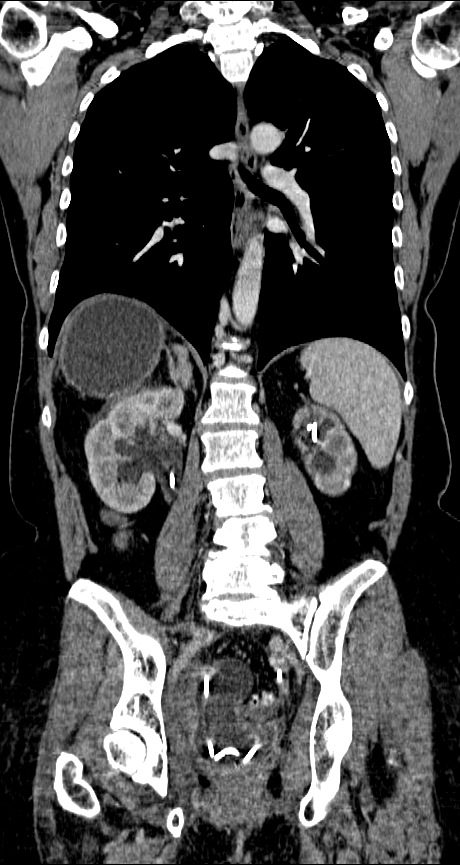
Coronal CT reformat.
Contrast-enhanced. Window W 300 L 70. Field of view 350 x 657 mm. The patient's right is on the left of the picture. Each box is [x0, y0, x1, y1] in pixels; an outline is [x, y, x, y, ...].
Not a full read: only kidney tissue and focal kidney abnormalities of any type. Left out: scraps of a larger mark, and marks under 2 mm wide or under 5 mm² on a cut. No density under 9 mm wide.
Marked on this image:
Right kidney tissue: [83, 387, 186, 515]. The left renal parenchyma is at [290, 405, 359, 498].
No focal abnormality is marked in either kidney on this image.